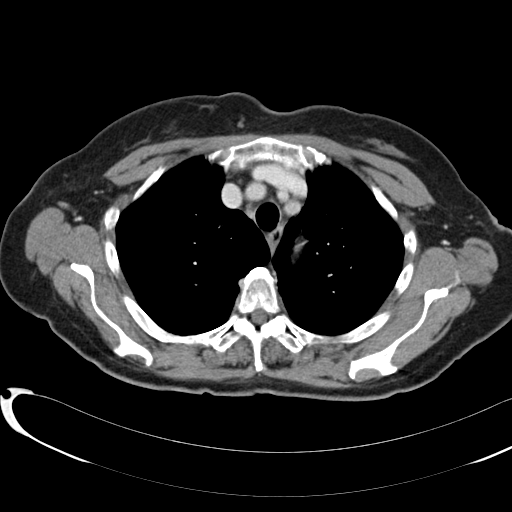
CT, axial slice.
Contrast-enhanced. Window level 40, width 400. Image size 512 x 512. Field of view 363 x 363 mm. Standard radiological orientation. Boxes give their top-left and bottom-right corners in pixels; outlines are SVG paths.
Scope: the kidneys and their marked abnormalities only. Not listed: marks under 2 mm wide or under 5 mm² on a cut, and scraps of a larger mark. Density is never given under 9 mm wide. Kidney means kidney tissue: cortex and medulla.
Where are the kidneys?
The slice lies above the level of the kidneys, by roughly 21 cm; no kidney tissue is cut.
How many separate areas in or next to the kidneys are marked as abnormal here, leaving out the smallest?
None.